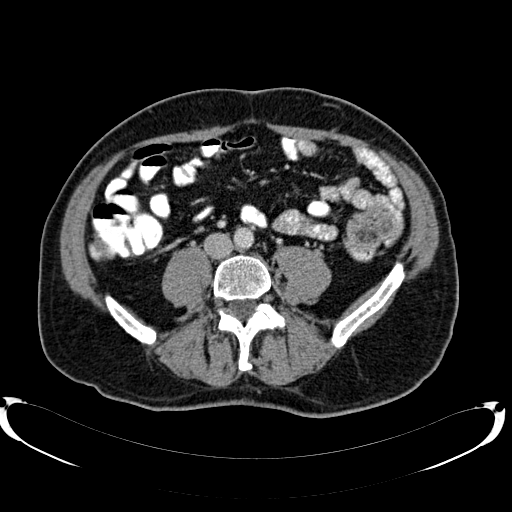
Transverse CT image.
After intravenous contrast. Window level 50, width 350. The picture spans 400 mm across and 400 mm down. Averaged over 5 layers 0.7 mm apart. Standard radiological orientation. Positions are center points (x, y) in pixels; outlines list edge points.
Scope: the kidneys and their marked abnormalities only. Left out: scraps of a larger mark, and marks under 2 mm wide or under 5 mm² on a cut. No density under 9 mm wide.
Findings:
No kidney is on this slice, which lies roughly 3 cm below the level of the kidneys.